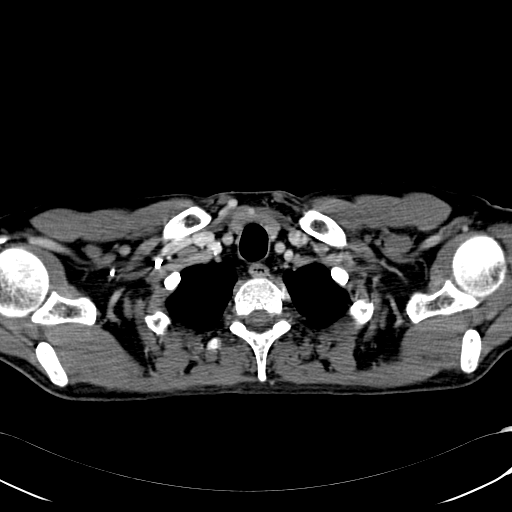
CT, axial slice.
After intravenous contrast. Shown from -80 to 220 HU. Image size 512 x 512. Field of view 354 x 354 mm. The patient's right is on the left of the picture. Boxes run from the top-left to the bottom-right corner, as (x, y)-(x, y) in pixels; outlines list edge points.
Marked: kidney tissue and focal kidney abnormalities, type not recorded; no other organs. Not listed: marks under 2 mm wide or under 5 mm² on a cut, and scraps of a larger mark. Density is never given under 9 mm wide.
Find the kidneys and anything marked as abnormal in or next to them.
The slice lies above the level of the kidneys, by roughly 29 cm; no kidney tissue is cut.